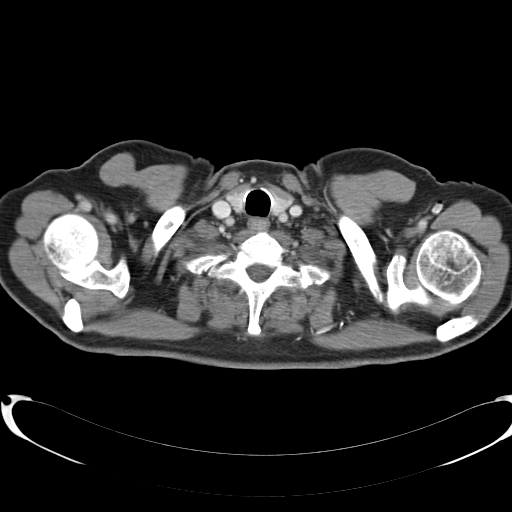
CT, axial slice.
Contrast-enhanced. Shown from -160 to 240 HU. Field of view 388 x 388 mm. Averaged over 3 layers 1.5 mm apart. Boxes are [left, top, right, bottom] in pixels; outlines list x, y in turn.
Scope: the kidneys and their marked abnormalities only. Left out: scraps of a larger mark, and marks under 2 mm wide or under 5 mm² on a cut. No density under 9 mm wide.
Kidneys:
The slice lies above the level of the kidneys, by roughly 30 cm; no kidney tissue is cut.